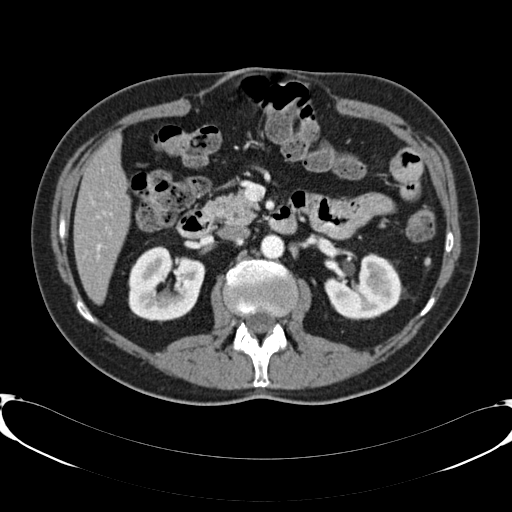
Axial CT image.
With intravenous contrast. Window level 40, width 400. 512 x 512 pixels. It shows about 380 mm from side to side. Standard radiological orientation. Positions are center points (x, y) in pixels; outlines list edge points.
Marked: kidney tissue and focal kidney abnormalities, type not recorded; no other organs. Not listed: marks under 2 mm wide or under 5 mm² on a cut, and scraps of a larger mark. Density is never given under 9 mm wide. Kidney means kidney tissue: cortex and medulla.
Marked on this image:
Right kidney tissue: outline (154, 248) (166, 249) (168, 252) (168, 256) (171, 260) (170, 271) (167, 273) (166, 278) (163, 282) (159, 283) (155, 289) (156, 293) (160, 296) (176, 294) (177, 296) (177, 295) (179, 290) (179, 261) (182, 259) (199, 261) (205, 268) (205, 276) (203, 277) (201, 290) (199, 291) (197, 302) (191, 308) (191, 310) (184, 314) (182, 317) (174, 319) (146, 319) (133, 313) (131, 306) (129, 305) (129, 291) (131, 290) (131, 287) (129, 286) (129, 279) (131, 278) (133, 265) (140, 258) (140, 256) (142, 256) (150, 249). Left kidney tissue: outline (369, 254) (376, 254) (378, 256) (383, 257) (395, 268) (396, 273) (399, 276) (400, 285) (402, 286) (402, 294) (400, 295) (399, 302) (391, 310) (386, 311) (385, 313) (378, 315) (377, 317) (357, 319) (345, 317) (344, 315) (338, 313) (331, 305) (329, 296) (326, 292) (326, 282) (329, 279) (335, 279) (339, 282) (345, 283) (353, 290) (355, 290) (358, 284) (360, 283) (362, 257); the slice crosses its mid portion.
No focal abnormality is marked in either kidney on this image.